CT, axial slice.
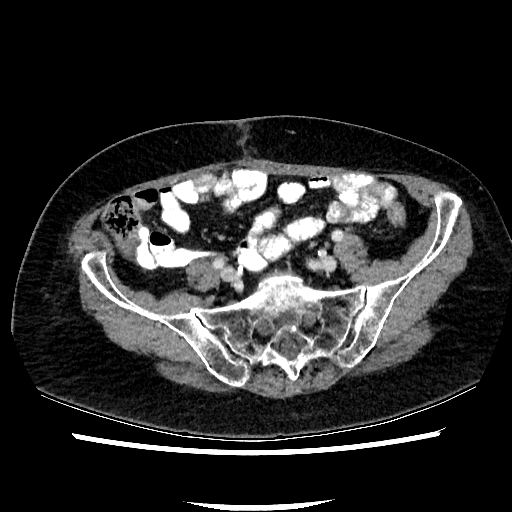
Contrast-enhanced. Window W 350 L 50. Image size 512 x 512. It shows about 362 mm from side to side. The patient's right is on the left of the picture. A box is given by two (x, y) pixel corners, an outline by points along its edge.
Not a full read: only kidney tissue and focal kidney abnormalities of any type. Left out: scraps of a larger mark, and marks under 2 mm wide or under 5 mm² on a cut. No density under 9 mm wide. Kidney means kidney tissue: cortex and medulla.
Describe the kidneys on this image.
This slice is roughly 6 cm below the level of the kidneys and shows no kidney.